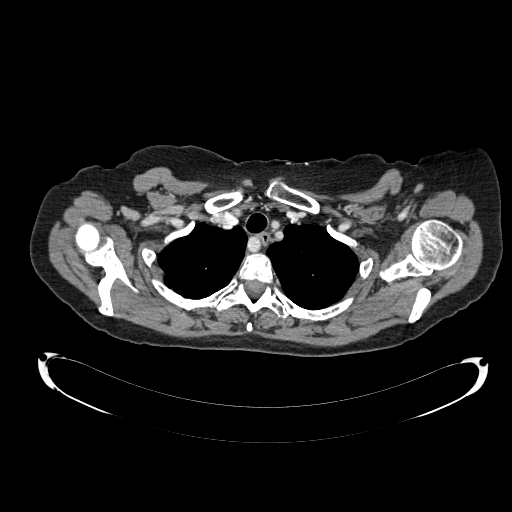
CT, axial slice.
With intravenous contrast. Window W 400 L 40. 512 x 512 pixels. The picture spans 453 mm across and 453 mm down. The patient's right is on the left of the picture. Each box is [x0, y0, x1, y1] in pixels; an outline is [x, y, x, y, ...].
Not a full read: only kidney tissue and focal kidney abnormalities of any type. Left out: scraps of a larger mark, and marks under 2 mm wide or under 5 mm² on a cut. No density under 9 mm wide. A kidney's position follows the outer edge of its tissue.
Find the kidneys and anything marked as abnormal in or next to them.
This slice is roughly 24 cm above the level of the kidneys and shows no kidney.